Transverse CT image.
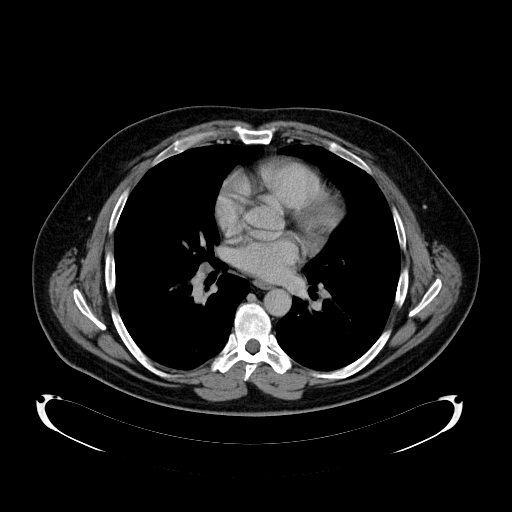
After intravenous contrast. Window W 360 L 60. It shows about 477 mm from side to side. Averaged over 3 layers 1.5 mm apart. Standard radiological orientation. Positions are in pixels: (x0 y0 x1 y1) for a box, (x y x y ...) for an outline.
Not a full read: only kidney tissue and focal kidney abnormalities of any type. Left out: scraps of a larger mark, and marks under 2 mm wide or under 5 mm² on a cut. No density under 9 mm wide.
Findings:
No kidney is on this slice, which lies about 13 cm above the level of the kidneys.